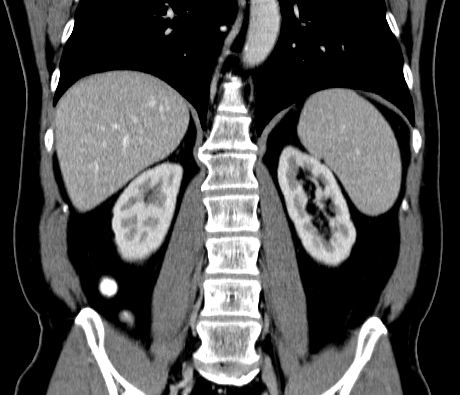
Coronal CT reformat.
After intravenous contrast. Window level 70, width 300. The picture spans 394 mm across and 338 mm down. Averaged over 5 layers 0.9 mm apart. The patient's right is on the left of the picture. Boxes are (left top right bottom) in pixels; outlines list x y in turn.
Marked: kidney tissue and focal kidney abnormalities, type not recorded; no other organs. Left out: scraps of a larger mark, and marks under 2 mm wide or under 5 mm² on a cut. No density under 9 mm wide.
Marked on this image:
Right kidney tissue: outline (164 162 175 163 180 165 183 169 182 179 177 190 176 203 171 222 160 243 158 250 146 258 140 260 128 259 124 257 119 251 115 240 116 234 112 228 113 211 116 202 119 199 121 193 130 185 134 179 146 170 154 168). Left kidney tissue: outline (287 146 292 146 302 154 315 157 326 166 335 177 340 192 346 202 350 218 356 230 356 241 350 249 348 256 334 264 326 263 309 254 301 241 294 223 291 219 289 211 287 209 285 197 281 191 277 172 281 154).
No focal abnormality is marked in the right kidney on this image.